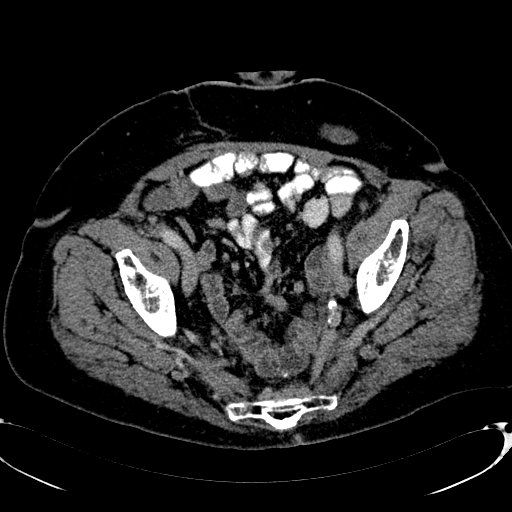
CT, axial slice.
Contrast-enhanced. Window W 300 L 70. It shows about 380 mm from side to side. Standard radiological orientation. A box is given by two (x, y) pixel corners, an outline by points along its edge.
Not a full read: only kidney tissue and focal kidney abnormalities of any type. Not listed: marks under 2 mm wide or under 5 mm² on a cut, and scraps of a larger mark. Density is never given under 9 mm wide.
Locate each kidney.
This slice is roughly 8 cm below the level of the kidneys and shows no kidney.
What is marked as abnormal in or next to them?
None.